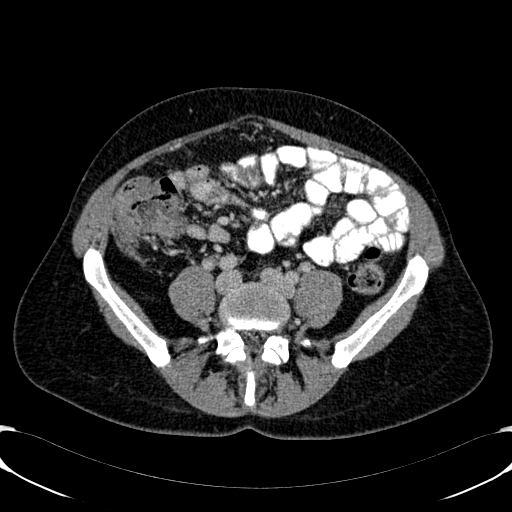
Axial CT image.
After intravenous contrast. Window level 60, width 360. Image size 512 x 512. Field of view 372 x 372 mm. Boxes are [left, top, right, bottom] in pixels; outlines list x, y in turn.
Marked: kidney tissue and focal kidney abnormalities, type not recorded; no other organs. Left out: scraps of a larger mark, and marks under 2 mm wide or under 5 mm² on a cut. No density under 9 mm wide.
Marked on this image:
No kidney is on this slice, which lies roughly 3 cm below the level of the kidneys.